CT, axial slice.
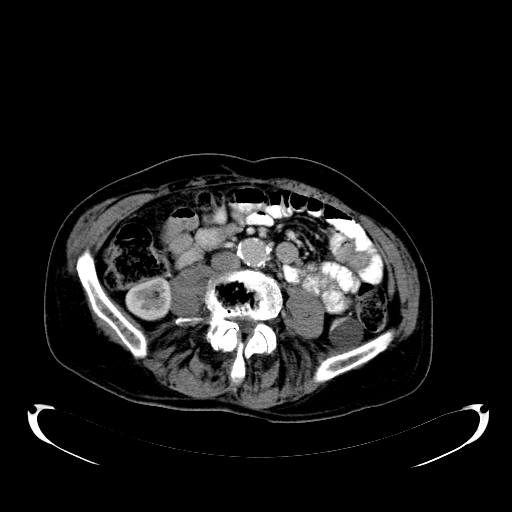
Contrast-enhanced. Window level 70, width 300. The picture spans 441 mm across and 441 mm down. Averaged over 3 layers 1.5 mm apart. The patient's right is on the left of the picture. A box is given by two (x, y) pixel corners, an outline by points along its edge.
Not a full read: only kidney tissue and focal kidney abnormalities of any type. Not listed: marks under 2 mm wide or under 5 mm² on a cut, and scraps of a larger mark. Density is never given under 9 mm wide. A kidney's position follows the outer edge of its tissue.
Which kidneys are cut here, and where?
Right kidney tissue: outline (159, 276) (164, 277) (170, 283) (172, 304) (170, 311) (164, 318) (155, 320) (154, 322) (149, 322) (148, 320) (140, 318) (136, 316) (133, 312) (131, 312) (127, 307) (125, 298) (131, 287) (133, 287) (135, 284) (143, 282) (147, 279) (151, 279) (152, 277); the slice crosses its lower pole. Left kidney tissue: (327, 316)-(347, 333).
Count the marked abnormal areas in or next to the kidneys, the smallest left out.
One.
The left kidney has an abnormality of 32 mm, at (328, 317)-(365, 351); average density 10 HU, close to water in density.